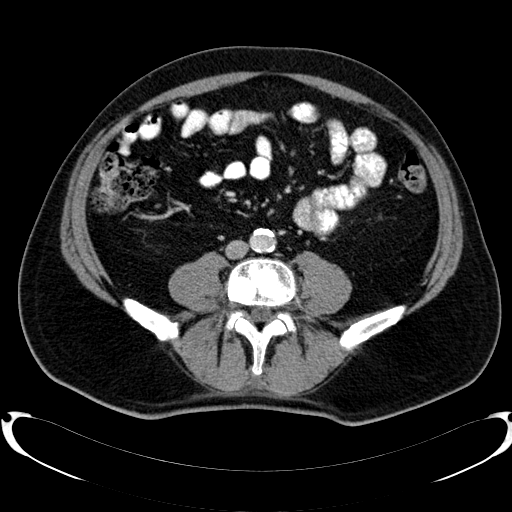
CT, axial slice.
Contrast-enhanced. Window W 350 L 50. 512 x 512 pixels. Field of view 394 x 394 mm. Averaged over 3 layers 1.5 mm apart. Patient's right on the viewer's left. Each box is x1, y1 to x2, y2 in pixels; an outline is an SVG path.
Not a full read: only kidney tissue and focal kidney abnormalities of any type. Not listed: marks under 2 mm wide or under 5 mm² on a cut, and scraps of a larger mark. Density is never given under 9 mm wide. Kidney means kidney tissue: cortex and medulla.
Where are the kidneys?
No kidney is on this slice, which lies about 3 cm below the level of the kidneys.
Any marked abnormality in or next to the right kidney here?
No.
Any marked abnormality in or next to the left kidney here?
No.